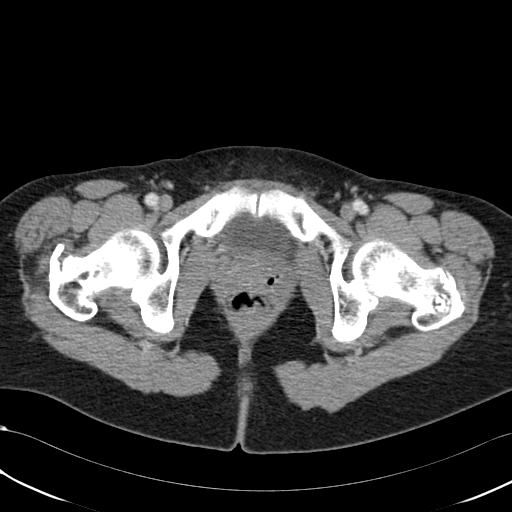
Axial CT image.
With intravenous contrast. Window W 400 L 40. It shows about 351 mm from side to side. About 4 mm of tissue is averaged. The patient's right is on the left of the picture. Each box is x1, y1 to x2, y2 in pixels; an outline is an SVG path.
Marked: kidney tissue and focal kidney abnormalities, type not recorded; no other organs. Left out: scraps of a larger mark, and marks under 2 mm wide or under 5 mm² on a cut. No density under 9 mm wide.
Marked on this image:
No kidney is on this slice, which lies about 19 cm below the level of the kidneys.